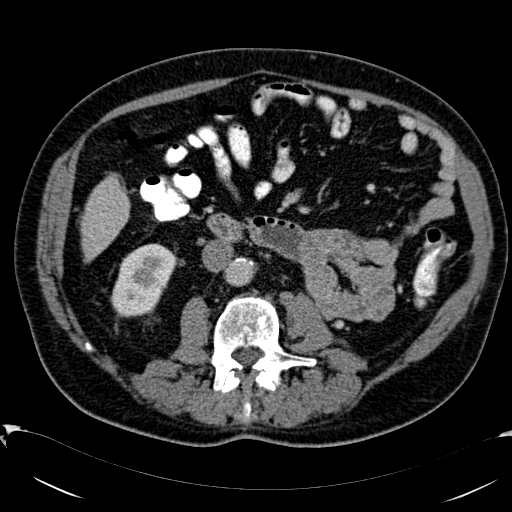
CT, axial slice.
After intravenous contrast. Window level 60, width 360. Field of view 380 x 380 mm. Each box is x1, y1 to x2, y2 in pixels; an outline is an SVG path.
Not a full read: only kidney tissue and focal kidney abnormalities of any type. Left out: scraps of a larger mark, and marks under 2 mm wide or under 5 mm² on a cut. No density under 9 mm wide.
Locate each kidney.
Right kidney tissue: outline M150 244H158L161 247L168 249L175 256L177 263L175 264L174 271L172 272L170 279L168 280L167 286L164 289L162 296L160 297L158 305L151 313L141 315H129L128 317L126 315H121L113 306L112 300L113 291L115 290L117 280L119 279L121 263L123 262L125 257L130 255L136 249L145 247L146 245Z, at the level of its lower third. No left kidney on this image.
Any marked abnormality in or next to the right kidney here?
No. No lesion is recorded in the right kidney on this cut.
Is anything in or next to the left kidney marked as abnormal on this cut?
No.